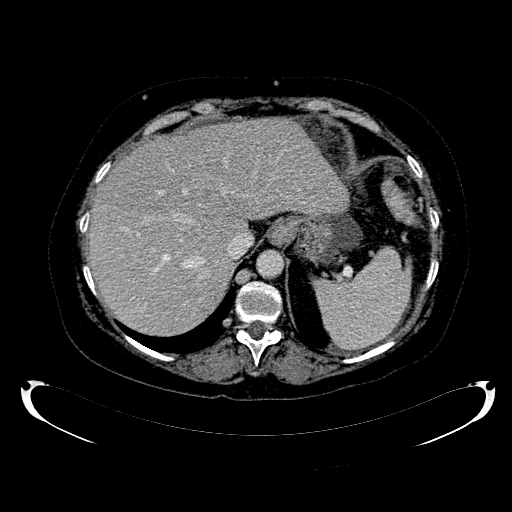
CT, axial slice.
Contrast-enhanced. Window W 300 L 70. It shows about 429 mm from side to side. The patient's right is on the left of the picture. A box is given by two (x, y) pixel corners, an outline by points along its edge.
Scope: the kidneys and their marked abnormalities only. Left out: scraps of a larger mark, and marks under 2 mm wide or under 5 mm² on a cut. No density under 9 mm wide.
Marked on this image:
The slice lies above the level of the kidney, by roughly 3 cm; no kidney tissue is cut.